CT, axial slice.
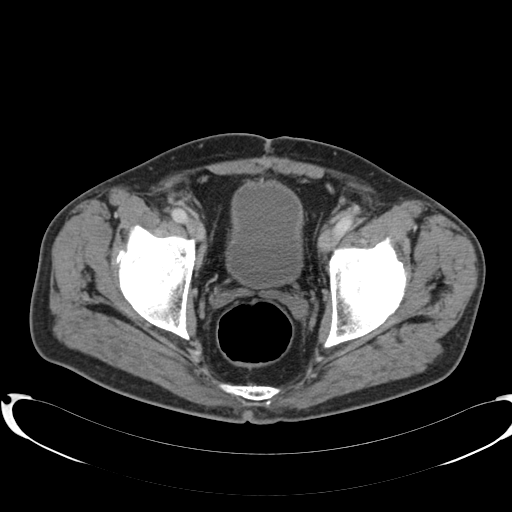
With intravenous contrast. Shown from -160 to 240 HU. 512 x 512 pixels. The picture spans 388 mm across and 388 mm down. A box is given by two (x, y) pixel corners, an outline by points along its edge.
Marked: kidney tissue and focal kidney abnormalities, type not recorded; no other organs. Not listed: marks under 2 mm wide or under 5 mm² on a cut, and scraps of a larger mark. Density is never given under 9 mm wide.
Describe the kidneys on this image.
This slice is roughly 13 cm below the level of the kidneys and shows no kidney.